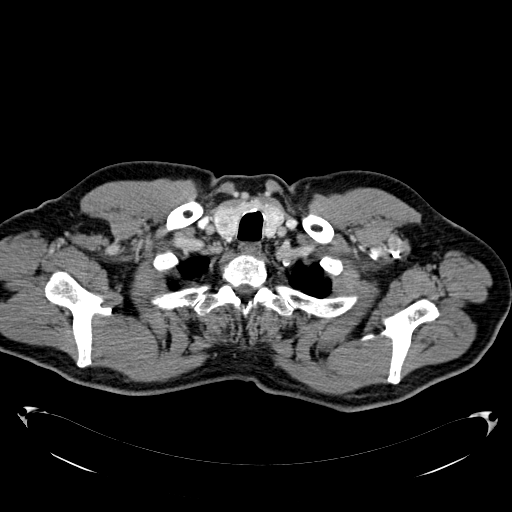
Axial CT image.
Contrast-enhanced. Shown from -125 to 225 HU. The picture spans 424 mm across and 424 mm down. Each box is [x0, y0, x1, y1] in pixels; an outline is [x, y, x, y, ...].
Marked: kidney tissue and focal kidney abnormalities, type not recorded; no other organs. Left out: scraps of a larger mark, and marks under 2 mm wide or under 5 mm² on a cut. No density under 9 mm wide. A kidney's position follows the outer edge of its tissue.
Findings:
The slice lies above the level of the kidney, by roughly 27 cm; no kidney tissue is cut.